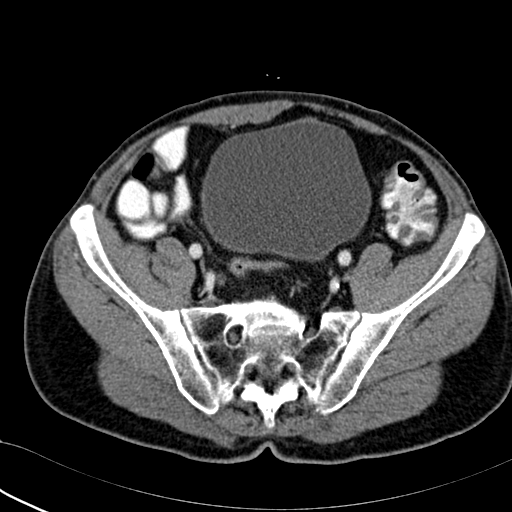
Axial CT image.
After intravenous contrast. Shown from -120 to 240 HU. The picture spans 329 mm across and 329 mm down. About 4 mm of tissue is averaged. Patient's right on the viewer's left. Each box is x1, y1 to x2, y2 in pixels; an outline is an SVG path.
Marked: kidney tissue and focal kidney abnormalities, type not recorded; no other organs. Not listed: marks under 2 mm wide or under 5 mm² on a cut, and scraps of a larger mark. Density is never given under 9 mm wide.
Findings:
The slice lies below the level of the kidney, by roughly 9 cm; no kidney tissue is cut.